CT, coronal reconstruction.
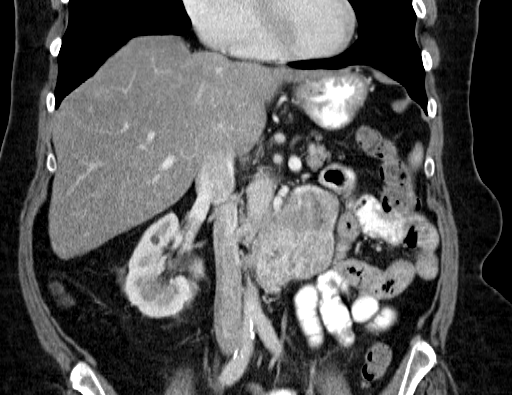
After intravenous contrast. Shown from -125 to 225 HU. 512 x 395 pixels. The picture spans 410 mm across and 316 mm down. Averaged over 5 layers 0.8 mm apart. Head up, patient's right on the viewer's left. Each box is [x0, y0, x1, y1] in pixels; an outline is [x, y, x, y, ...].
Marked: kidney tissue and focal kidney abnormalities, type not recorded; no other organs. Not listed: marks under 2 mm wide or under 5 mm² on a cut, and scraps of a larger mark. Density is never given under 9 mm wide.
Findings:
Right kidney [123, 210, 194, 319]. The left renal fossa holds no kidney.
- The right kidney has a lesion of 9 mm, at [150, 233, 161, 246].